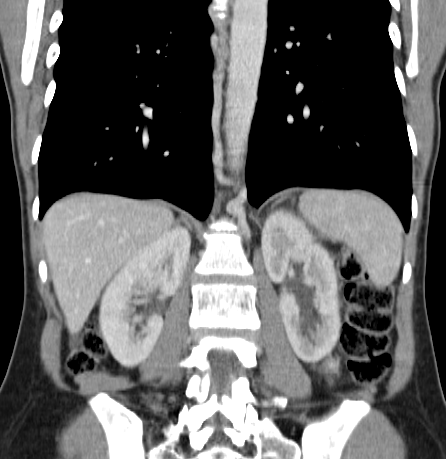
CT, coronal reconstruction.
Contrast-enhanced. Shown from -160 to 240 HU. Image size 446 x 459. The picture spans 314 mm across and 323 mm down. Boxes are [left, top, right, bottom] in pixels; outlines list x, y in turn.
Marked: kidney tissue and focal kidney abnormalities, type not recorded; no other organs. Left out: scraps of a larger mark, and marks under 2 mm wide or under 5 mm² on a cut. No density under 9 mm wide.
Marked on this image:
The right renal parenchyma is at [97, 226, 192, 369]. Left kidney [260, 210, 343, 365].
No focal abnormality is marked in either kidney on this image.